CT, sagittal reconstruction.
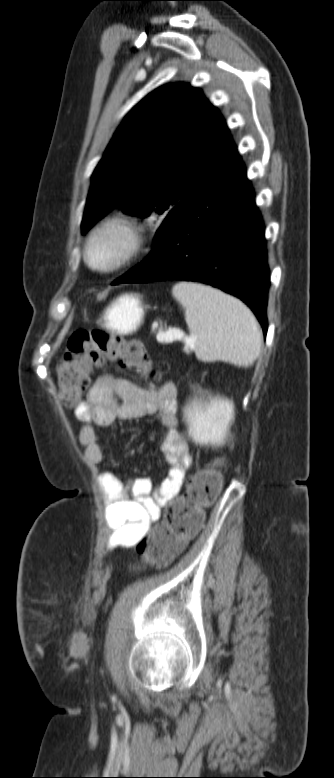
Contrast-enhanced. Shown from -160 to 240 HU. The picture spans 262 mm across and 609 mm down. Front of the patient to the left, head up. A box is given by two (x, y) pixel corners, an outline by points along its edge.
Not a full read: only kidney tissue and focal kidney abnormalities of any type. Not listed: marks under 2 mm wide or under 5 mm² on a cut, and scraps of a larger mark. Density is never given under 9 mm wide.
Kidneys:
Left kidney tissue: (182, 394)-(237, 448).
No focal abnormality is marked in the left kidney on this image.